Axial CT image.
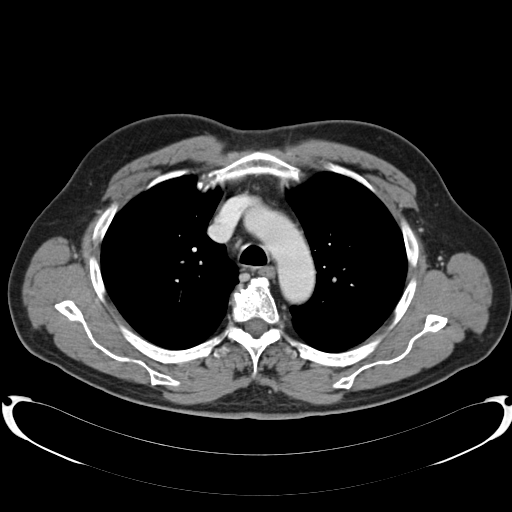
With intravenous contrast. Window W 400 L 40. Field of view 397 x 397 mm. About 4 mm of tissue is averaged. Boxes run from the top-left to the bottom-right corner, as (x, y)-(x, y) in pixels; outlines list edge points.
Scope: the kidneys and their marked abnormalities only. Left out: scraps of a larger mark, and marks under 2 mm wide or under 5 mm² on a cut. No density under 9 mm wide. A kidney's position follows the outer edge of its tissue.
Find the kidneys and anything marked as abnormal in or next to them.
This slice is about 21 cm above the level of the kidneys and shows no kidney.